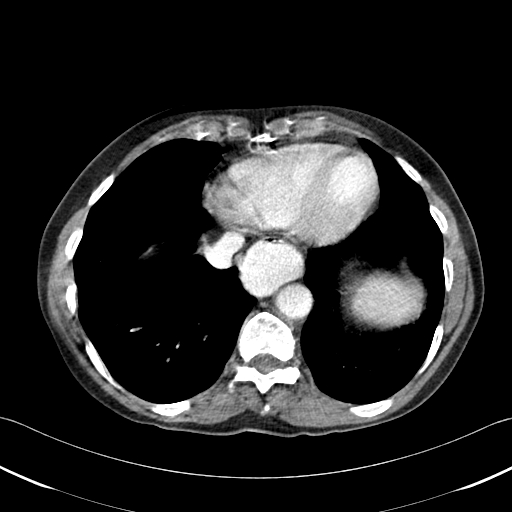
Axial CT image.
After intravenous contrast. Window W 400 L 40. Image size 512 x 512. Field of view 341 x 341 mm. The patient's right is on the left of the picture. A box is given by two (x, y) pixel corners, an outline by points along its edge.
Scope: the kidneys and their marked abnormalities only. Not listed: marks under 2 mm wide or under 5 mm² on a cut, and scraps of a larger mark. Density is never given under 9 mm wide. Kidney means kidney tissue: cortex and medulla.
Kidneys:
This slice is about 4 cm above the level of the kidneys and shows no kidney.